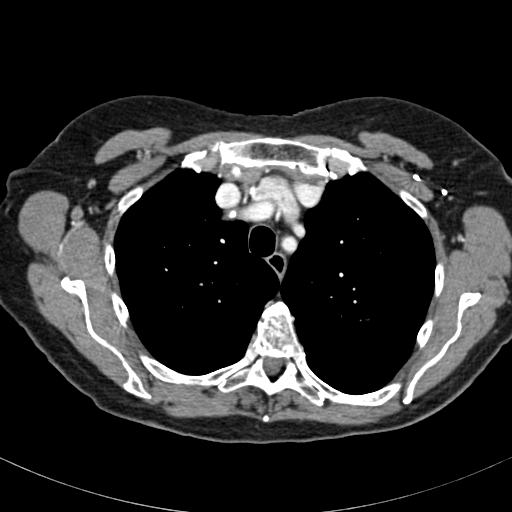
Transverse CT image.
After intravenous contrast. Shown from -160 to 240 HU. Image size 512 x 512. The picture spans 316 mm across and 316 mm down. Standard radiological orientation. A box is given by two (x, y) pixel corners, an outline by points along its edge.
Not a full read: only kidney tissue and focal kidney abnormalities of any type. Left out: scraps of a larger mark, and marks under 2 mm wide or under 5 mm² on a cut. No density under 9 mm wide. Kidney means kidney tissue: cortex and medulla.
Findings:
No kidney is on this slice, which lies about 14 cm above the level of the kidneys.